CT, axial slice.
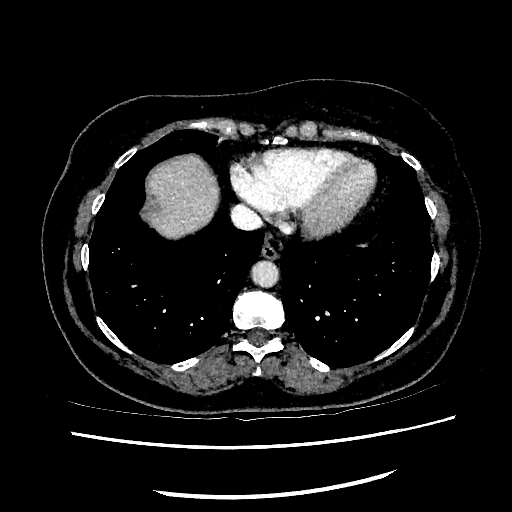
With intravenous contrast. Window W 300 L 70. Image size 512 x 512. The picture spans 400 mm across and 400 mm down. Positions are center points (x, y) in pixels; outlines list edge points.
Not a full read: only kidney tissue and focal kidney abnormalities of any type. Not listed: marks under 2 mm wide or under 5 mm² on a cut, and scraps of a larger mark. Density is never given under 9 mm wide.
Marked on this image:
The slice lies above the level of the kidneys, by roughly 4 cm; no kidney tissue is cut.